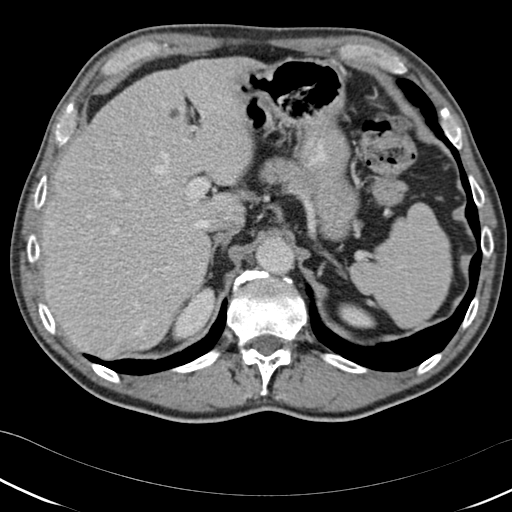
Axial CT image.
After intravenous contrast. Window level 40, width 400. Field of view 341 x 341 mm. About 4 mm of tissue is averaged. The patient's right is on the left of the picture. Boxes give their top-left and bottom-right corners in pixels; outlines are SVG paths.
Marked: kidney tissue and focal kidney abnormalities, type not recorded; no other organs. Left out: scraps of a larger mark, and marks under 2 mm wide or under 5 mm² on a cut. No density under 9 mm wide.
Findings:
The right renal parenchyma is at x1=171 y1=286 x2=217 y2=341, cut through its upper pole. The left renal parenchyma is at x1=337 y1=303 x2=377 y2=331, cut through its upper pole.
No focal abnormality is marked in either kidney on this image.